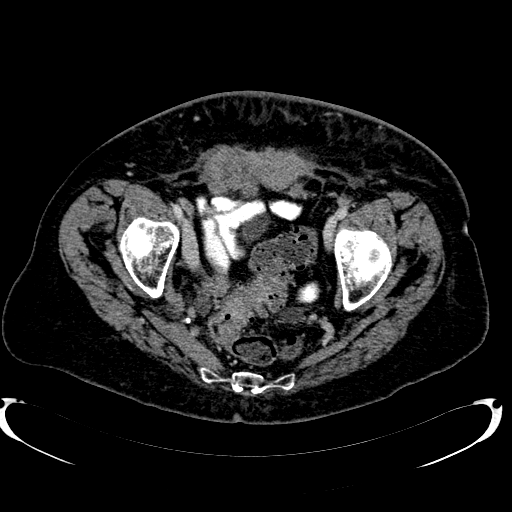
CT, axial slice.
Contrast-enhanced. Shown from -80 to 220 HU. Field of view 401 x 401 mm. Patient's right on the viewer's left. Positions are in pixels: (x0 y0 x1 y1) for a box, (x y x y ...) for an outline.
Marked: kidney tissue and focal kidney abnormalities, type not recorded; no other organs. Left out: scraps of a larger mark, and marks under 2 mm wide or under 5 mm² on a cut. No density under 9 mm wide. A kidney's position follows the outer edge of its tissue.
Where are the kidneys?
No kidney is on this slice, which lies about 11 cm below the level of the kidneys.
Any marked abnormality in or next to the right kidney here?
No.
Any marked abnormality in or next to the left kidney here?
No.